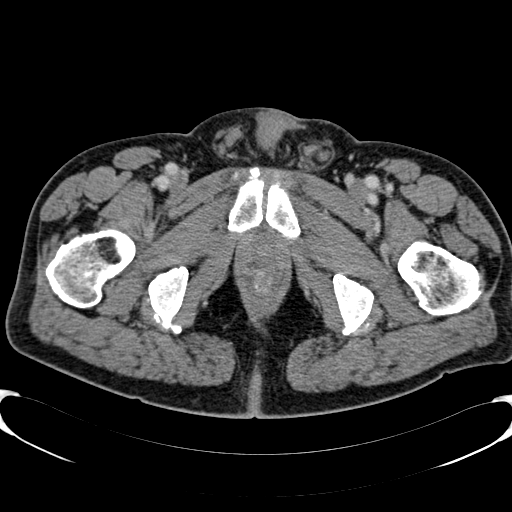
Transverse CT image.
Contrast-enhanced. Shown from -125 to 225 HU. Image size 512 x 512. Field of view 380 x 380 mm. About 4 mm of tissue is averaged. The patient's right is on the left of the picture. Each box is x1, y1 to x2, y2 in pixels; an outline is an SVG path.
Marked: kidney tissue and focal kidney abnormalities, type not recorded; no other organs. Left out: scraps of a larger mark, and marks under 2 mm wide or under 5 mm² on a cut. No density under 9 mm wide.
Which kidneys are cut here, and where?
The slice lies below the level of the kidneys, by about 20 cm; no kidney tissue is cut.
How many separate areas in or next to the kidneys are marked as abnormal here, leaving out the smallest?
None.